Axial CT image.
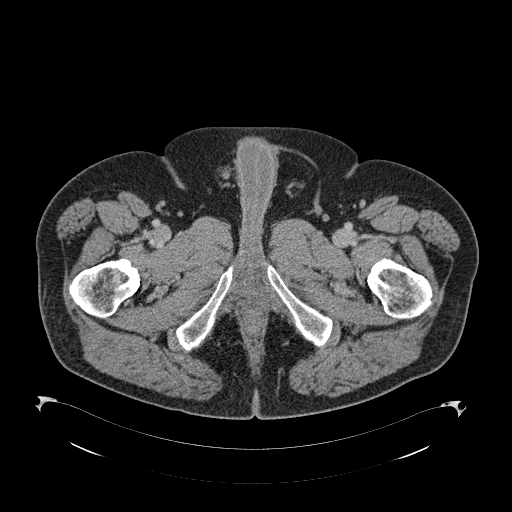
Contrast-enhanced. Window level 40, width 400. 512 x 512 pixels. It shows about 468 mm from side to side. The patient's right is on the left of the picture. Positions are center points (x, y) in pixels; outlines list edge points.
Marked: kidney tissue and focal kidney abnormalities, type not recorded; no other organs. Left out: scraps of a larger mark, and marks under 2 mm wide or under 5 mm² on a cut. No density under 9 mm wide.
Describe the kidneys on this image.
The slice lies below the level of the kidneys, by about 27 cm; no kidney tissue is cut.